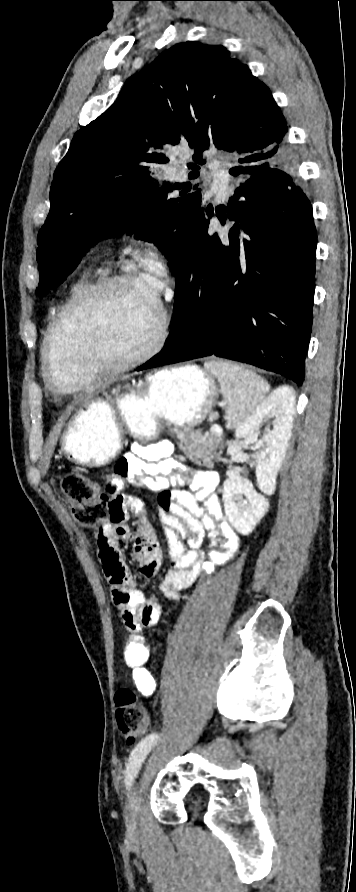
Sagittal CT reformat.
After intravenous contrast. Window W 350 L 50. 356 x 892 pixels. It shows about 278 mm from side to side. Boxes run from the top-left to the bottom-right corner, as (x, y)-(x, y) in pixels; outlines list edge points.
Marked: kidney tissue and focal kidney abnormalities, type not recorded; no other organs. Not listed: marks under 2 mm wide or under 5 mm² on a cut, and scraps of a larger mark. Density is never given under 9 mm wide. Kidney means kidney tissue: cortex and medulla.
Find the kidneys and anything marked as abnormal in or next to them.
Left kidney tissue: in two parts, outline (230, 478) (245, 478) (249, 480) (252, 484) (251, 487) (258, 494) (263, 494) (264, 499) (269, 503) (253, 530) (247, 534) (239, 533) (231, 524) (225, 513) (223, 499) (223, 483) (225, 480) and outline (280, 385) (288, 385) (294, 391) (294, 415) (292, 431) (290, 433) (290, 440) (287, 444) (286, 451) (280, 462) (279, 470) (276, 476) (276, 485) (271, 493) (265, 494) (258, 487) (258, 476) (256, 468) (261, 455) (265, 451) (272, 437) (273, 429) (278, 422) (277, 417) (274, 412) (270, 412) (266, 419) (256, 427) (257, 431) (254, 433) (250, 433) (245, 437) (236, 438) (236, 430) (243, 421) (250, 418) (257, 411) (270, 394).
The left kidney shows no marked lesion here.